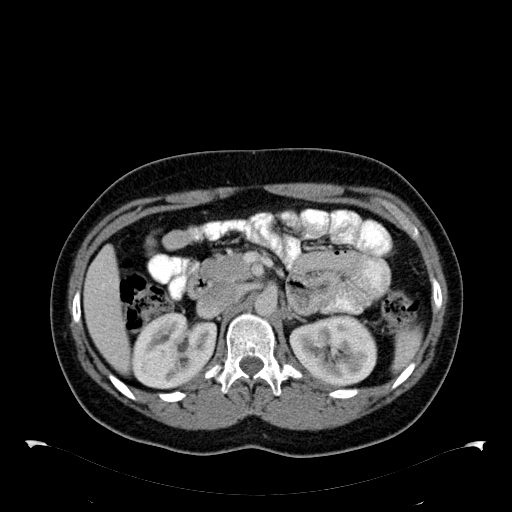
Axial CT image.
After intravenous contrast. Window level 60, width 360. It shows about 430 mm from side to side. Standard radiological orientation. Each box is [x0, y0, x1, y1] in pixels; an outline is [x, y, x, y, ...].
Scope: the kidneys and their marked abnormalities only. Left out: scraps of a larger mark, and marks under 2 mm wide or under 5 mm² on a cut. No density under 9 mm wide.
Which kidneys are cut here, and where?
The right renal parenchyma is at [132, 311, 218, 391]; the slice crosses its middle third. Left kidney tissue: [287, 315, 378, 388].
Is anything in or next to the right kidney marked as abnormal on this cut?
No. No lesion is recorded in the right kidney on this cut.
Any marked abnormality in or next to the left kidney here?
No. No lesion is recorded in the left kidney on this cut.